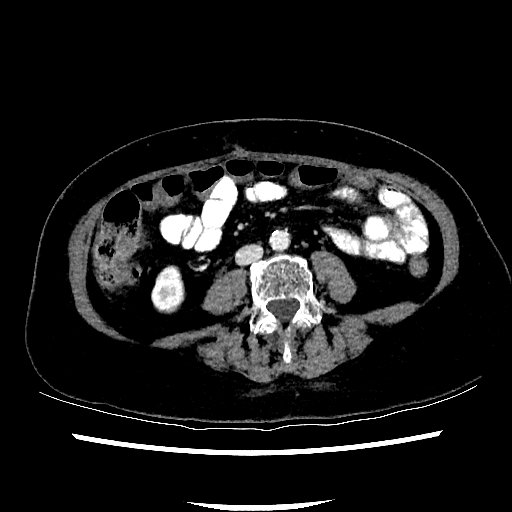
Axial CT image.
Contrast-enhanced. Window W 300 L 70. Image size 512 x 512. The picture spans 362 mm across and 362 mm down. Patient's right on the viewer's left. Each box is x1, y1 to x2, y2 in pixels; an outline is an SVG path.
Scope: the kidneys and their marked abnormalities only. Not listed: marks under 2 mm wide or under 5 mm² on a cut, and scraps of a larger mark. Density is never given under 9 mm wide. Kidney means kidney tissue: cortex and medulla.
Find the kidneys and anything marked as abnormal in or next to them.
Right kidney tissue: outline M167 269H175L178 273L183 288V296L180 304L174 310L160 311L154 305L153 293L158 277Z, cut through its lower pole. The left kidney ends at about this level.
No abnormality is recorded in the right kidney on this cut.